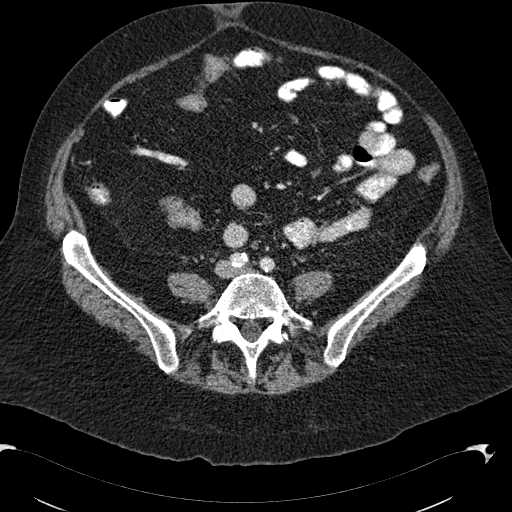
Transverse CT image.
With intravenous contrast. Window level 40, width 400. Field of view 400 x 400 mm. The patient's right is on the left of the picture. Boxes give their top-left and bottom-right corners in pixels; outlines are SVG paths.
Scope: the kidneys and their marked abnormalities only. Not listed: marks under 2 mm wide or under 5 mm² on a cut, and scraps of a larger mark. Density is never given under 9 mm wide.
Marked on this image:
This slice is roughly 4 cm below the level of the kidneys and shows no kidney.